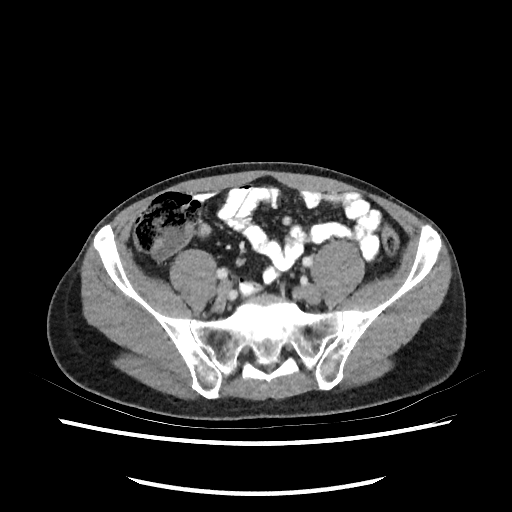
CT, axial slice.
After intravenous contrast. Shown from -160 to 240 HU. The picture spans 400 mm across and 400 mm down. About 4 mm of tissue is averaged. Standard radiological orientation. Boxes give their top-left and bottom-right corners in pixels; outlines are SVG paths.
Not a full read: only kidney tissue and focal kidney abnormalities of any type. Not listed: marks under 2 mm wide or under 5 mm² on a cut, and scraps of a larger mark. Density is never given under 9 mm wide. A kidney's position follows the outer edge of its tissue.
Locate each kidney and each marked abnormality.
This slice is about 9 cm below the level of the kidneys and shows no kidney.